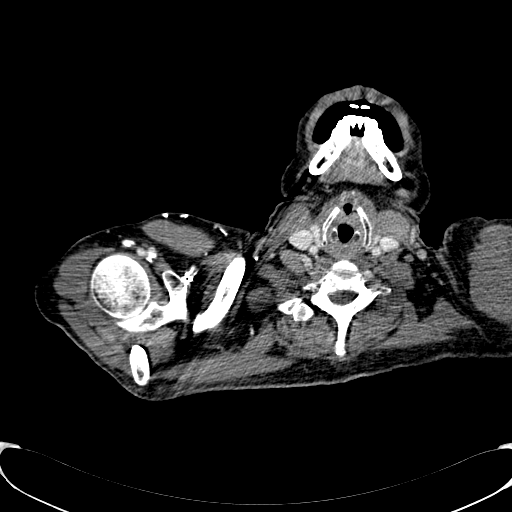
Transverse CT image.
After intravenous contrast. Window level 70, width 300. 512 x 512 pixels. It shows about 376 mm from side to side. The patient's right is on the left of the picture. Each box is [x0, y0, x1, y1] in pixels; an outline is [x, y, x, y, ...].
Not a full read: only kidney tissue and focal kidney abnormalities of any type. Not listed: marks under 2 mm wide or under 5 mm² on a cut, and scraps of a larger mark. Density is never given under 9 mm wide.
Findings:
No kidney is on this slice, which lies roughly 27 cm above the level of the kidneys.